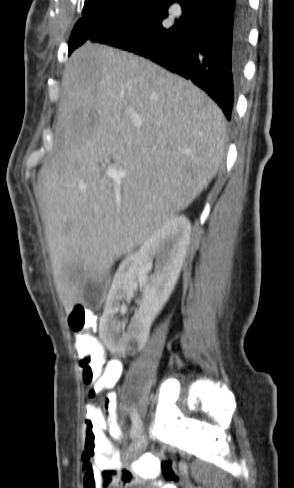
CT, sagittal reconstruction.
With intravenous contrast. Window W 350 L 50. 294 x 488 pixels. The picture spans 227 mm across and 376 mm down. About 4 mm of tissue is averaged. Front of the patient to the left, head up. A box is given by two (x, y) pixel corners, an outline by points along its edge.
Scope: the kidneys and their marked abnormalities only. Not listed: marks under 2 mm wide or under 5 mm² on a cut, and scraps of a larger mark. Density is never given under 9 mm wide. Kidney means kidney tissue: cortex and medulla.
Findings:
The right renal parenchyma is at (97, 214)-(193, 360).
0.9 x 0.8 cm focal lesion of the right kidney, lower pole, at (126, 339)-(139, 352).